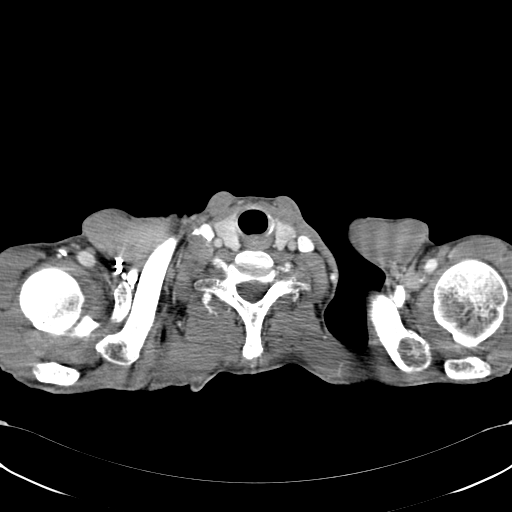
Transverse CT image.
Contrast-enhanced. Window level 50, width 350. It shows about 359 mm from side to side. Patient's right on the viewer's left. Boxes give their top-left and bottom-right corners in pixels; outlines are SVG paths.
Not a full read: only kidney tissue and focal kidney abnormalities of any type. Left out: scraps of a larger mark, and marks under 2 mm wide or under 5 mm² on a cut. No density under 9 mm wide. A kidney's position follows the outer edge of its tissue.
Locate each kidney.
No kidney is on this slice, which lies about 33 cm above the level of the kidney.
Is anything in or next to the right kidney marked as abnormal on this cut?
No.
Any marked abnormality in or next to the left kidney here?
No.